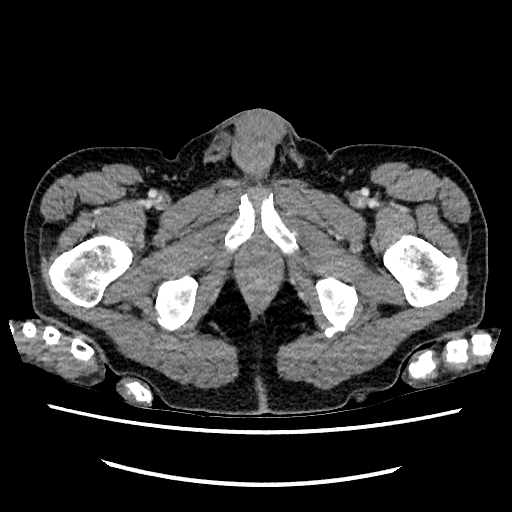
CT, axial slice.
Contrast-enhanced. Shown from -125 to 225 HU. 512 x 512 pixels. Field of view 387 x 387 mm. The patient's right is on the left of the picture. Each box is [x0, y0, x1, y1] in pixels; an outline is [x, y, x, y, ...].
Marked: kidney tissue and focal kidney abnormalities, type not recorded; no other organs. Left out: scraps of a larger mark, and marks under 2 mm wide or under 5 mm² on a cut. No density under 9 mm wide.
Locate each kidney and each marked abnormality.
The slice lies below the level of the kidney, by roughly 22 cm; no kidney tissue is cut.